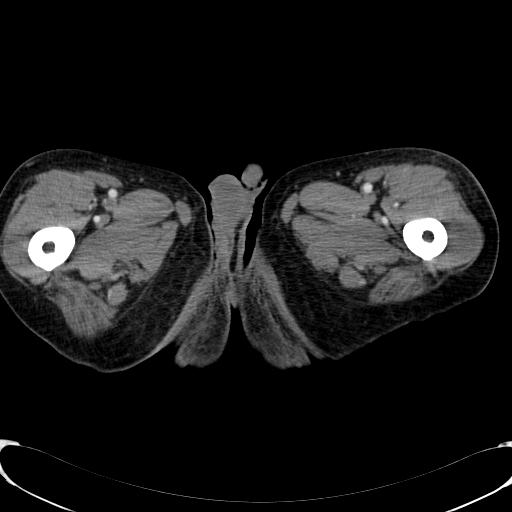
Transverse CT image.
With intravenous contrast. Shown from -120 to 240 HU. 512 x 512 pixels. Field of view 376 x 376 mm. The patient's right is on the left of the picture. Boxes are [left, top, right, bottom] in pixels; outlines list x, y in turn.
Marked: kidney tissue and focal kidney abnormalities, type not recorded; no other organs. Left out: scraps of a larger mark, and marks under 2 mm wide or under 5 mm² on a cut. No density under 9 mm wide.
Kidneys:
No kidney is on this slice, which lies about 26 cm below the level of the kidneys.